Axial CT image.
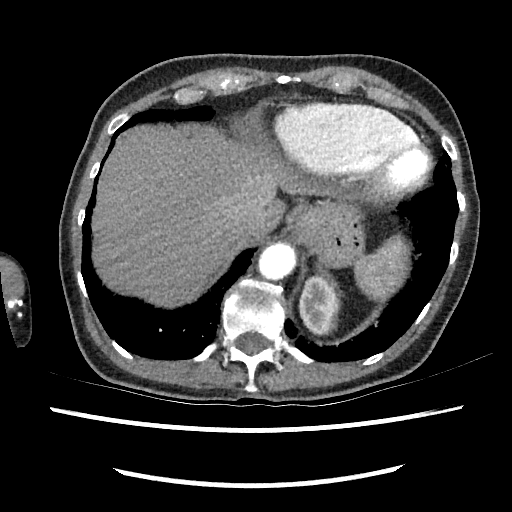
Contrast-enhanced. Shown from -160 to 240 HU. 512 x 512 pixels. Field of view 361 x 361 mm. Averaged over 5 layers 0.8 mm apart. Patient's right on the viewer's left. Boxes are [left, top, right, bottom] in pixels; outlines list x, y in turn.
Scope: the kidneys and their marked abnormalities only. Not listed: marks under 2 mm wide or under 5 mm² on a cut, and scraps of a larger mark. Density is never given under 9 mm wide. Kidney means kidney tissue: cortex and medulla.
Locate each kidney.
No right kidney on this image. Left kidney tissue: [298, 276, 340, 336]; the slice crosses its upper pole.
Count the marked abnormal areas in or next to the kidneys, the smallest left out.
None.
The left kidney shows no marked lesion here.